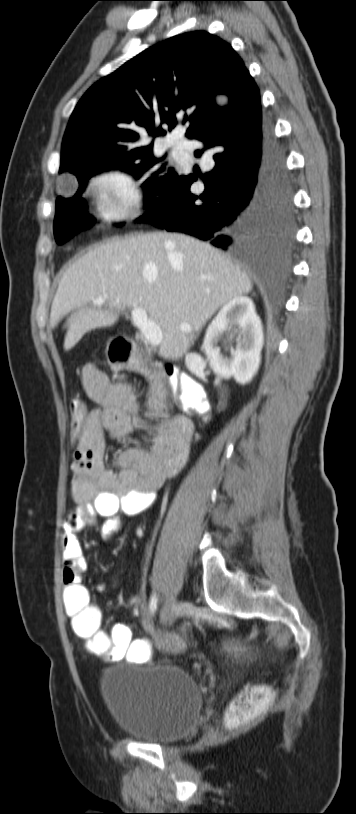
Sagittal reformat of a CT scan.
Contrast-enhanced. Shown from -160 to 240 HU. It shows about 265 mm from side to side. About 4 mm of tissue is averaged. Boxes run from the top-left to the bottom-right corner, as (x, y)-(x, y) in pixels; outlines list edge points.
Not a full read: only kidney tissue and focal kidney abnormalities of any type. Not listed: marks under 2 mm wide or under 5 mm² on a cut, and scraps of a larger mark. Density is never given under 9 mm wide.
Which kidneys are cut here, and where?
Right kidney tissue: outline (239, 296) (249, 296) (252, 301) (256, 304) (256, 313) (259, 315) (261, 319) (263, 334) (263, 351) (259, 362) (259, 368) (251, 381) (247, 384) (238, 383) (231, 378) (221, 377) (211, 367) (210, 361) (202, 348) (208, 325) (211, 323) (224, 306).
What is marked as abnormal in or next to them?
No lesion is recorded in the right kidney on this cut.